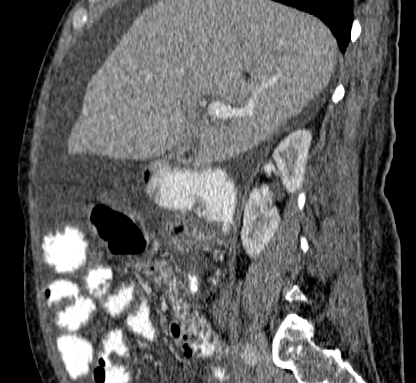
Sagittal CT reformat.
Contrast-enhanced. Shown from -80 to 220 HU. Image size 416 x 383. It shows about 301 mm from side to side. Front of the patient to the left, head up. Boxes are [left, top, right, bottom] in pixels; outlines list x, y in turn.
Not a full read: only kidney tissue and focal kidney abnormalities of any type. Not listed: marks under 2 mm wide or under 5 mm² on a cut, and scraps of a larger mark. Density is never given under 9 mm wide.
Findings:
Right kidney tissue: in two parts, outline [255, 188, 267, 191, 269, 195, 269, 202, 279, 212, 279, 223, 266, 248, 255, 257, 251, 257, 245, 252, 244, 245, 241, 240, 241, 232, 243, 230, 245, 205, 251, 191] and outline [297, 128, 307, 128, 312, 135, 312, 142, 310, 144, 308, 157, 305, 162, 305, 182, 299, 190, 290, 192, 283, 186, 283, 182, 279, 175, 276, 173, 276, 171, 274, 170, 276, 165, 274, 163, 273, 153, 281, 141].
No focal abnormality is marked in the right kidney on this image.